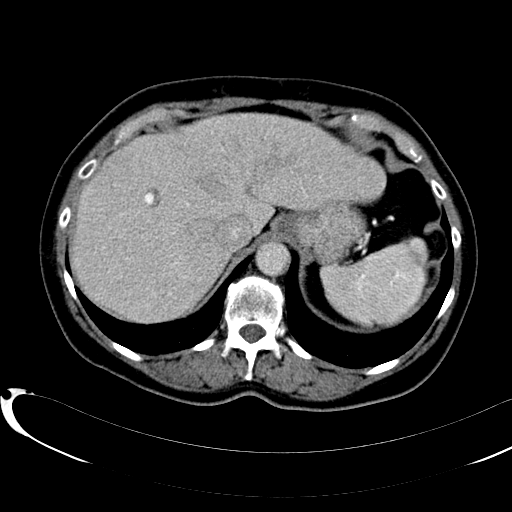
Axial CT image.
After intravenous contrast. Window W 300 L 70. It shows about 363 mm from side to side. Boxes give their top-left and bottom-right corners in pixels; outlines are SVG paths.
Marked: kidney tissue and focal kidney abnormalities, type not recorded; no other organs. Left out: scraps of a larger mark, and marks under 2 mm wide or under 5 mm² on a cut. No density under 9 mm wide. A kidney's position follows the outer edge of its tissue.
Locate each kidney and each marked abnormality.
No kidney is on this slice, which lies less than 3 cm above the level of the kidneys.